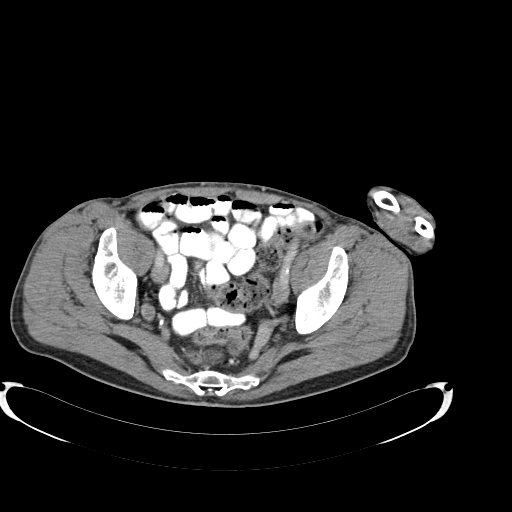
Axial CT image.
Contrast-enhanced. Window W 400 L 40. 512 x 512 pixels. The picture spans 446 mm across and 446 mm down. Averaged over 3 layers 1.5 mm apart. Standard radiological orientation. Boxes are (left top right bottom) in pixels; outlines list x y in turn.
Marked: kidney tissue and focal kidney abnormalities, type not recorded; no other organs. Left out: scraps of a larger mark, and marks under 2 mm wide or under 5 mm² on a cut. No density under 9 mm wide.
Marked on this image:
This slice is about 12 cm below the level of the kidneys and shows no kidney.